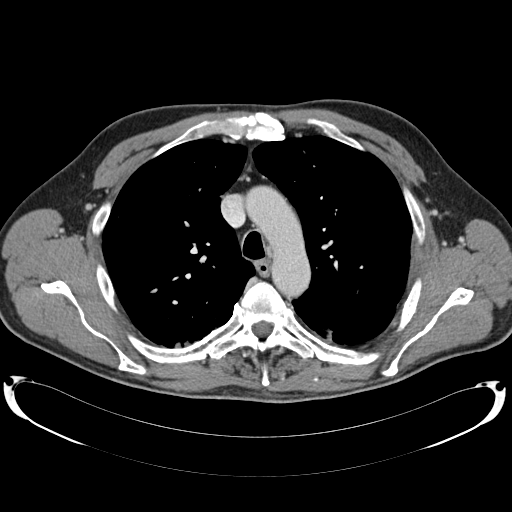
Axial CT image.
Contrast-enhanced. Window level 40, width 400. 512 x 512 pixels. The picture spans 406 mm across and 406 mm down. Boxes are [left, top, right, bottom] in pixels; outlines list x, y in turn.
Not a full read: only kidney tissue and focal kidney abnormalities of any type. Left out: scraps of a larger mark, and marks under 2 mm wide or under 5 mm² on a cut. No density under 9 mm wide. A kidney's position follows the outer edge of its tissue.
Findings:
The slice lies above the level of the kidneys, by roughly 21 cm; no kidney tissue is cut.